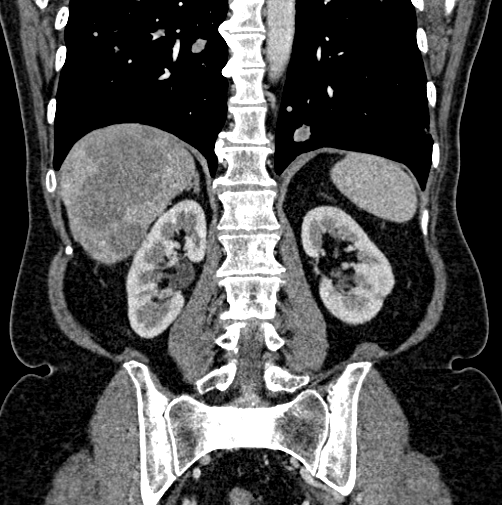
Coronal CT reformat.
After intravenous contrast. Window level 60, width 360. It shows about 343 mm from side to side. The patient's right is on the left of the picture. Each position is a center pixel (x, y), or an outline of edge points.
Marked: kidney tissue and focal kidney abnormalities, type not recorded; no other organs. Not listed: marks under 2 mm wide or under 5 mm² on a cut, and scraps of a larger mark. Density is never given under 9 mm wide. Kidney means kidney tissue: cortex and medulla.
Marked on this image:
Right kidney tissue: outline (184, 200) (193, 200) (204, 209) (204, 216) (206, 218) (207, 229) (207, 250) (202, 259) (198, 262) (192, 262) (189, 258) (186, 248) (185, 232) (183, 230) (181, 230) (177, 234) (173, 240) (173, 250) (163, 258) (163, 262) (159, 267) (161, 276) (157, 288) (160, 290) (167, 290) (171, 292) (180, 293) (182, 296) (183, 308) (180, 315) (159, 335) (150, 338) (144, 338) (136, 333) (130, 326) (129, 303) (125, 287) (127, 276) (130, 271) (134, 255) (148, 235) (154, 223) (166, 212). Left kidney tissue: outline (323, 206) (338, 208) (354, 219) (369, 239) (381, 251) (392, 268) (394, 282) (390, 292) (384, 299) (378, 313) (364, 322) (353, 324) (342, 321) (335, 314) (331, 313) (326, 307) (321, 295) (323, 278) (326, 278) (333, 285) (335, 284) (335, 281) (346, 284) (346, 286) (351, 290) (355, 286) (356, 285) (352, 281) (343, 279) (343, 276) (345, 275) (353, 275) (355, 273) (353, 270) (354, 266) (359, 263) (357, 258) (357, 251) (354, 246) (347, 240) (338, 240) (332, 238) (328, 234) (324, 234) (321, 236) (323, 252) (319, 257) (310, 257) (304, 250) (301, 234) (305, 216) (315, 208).
No lesion is recorded in either kidney on this cut.